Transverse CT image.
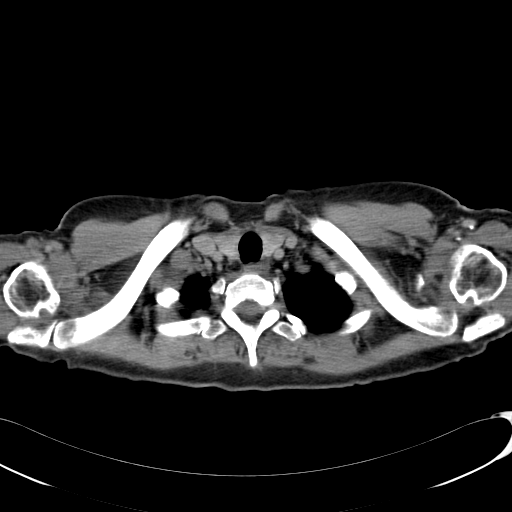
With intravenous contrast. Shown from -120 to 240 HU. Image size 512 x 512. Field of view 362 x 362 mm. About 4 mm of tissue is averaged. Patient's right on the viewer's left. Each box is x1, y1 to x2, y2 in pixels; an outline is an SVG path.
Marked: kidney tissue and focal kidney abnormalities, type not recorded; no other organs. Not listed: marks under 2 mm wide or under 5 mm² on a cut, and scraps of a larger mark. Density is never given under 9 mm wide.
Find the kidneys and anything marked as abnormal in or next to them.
No kidney is on this slice, which lies roughly 21 cm above the level of the kidneys.